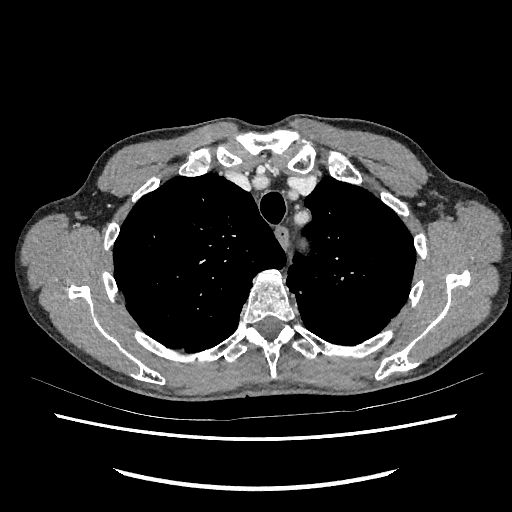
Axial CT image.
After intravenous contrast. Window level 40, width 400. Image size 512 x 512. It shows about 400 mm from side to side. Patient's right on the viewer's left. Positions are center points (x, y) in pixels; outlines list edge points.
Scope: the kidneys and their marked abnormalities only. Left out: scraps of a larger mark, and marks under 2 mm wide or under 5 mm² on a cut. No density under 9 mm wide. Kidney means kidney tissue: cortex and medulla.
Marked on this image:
This slice is about 22 cm above the level of the kidneys and shows no kidney.